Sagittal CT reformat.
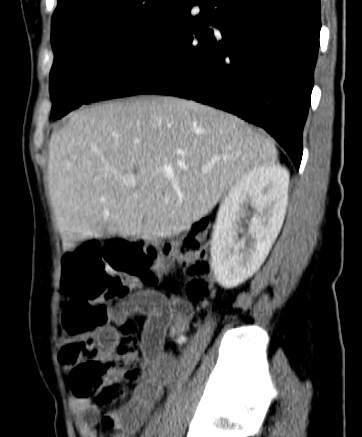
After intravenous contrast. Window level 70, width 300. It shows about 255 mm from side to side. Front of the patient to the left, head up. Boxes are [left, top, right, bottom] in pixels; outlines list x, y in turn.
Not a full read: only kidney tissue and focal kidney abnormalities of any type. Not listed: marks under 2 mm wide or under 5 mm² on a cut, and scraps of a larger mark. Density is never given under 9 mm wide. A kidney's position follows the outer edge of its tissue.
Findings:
Right kidney tissue: [209, 164, 291, 290].
No focal abnormality is recorded in the right kidney on this cut.